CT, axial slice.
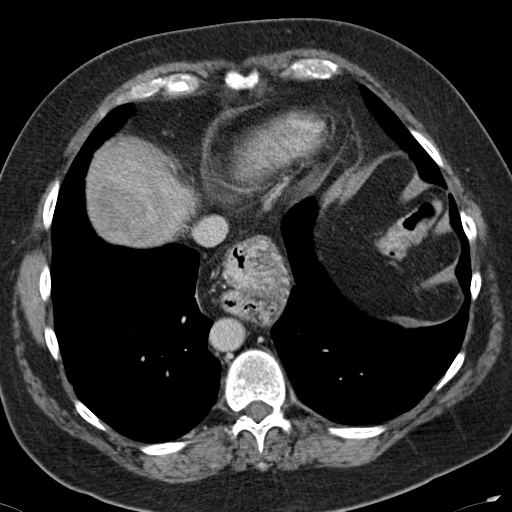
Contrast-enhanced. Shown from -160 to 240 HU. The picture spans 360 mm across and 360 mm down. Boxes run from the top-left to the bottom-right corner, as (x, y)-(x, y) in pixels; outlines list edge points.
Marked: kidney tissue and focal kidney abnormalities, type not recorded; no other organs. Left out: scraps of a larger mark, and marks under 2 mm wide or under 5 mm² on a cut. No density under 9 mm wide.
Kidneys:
This slice is about 6 cm above the level of the kidneys and shows no kidney.